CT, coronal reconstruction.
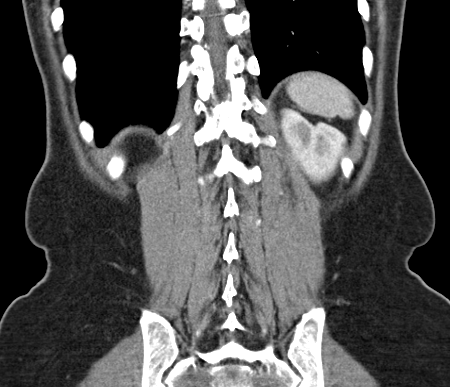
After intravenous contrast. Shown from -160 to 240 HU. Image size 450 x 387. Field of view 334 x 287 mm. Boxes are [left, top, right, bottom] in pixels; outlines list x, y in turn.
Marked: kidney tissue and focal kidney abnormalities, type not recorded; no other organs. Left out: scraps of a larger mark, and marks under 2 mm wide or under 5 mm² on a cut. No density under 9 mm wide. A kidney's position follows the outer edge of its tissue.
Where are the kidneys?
The right kidney is not seen on this cut. The left renal parenchyma is at [280, 109, 346, 180].
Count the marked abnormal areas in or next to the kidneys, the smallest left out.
None.
No abnormality is recorded in the left kidney on this cut.